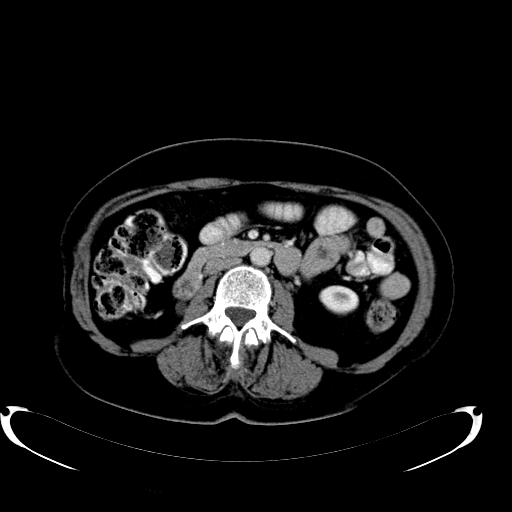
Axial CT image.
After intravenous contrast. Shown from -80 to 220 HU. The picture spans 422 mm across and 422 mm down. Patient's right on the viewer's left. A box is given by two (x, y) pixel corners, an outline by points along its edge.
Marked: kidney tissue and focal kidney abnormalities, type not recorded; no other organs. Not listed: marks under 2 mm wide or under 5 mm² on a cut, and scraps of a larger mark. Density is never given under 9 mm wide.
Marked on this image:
The right kidney is not seen on this cut. The left renal parenchyma is at (317, 283)-(361, 316); the slice crosses its lower pole.
No lesion is recorded in the left kidney on this cut.